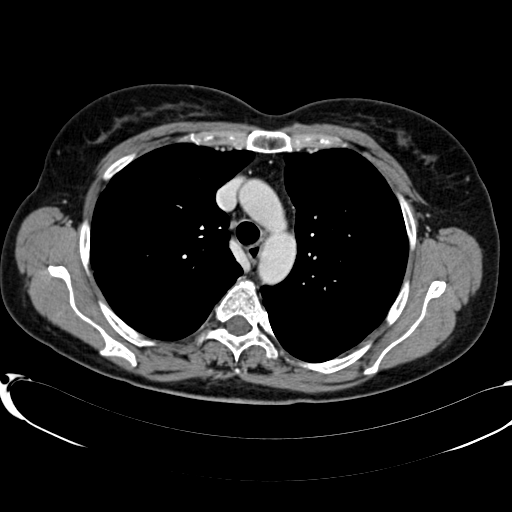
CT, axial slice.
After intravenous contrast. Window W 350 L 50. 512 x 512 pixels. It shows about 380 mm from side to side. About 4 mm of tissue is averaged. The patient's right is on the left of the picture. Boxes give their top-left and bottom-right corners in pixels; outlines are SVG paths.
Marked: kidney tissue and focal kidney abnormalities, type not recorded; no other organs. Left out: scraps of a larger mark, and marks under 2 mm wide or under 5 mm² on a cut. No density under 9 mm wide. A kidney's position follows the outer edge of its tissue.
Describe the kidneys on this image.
This slice is roughly 21 cm above the level of the kidneys and shows no kidney.